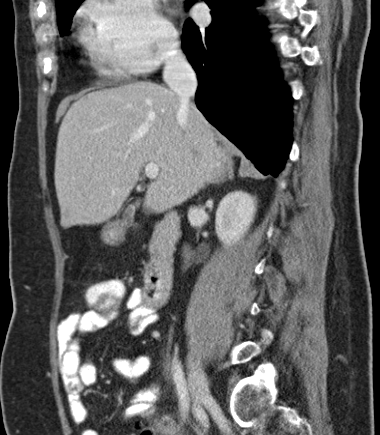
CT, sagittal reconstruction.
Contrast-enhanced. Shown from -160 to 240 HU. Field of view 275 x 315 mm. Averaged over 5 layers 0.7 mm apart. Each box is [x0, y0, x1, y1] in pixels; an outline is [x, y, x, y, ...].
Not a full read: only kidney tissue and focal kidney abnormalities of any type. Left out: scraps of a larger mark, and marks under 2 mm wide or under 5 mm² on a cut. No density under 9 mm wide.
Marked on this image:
Right kidney [213, 188, 259, 248].
No focal abnormality is recorded in the right kidney on this cut.